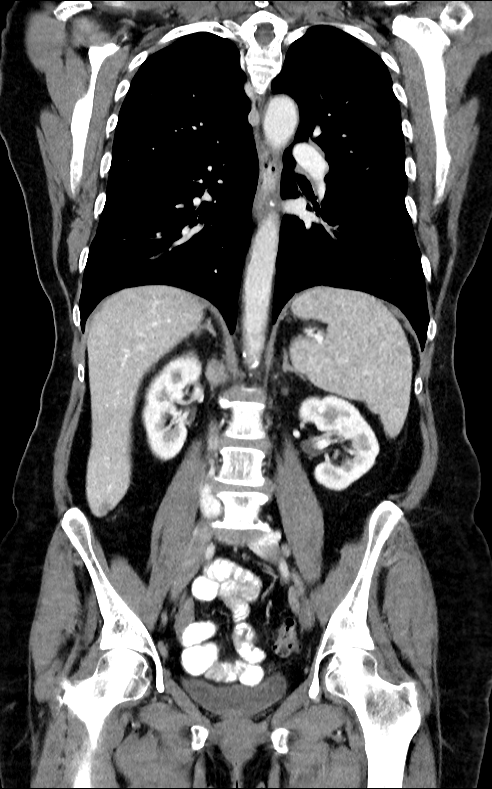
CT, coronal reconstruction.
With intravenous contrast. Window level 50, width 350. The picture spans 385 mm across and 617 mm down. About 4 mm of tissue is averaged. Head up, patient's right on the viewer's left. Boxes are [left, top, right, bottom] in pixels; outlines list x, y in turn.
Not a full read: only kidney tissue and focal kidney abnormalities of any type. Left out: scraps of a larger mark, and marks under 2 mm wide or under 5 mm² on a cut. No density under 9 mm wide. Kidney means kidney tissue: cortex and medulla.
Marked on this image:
Right kidney tissue: [143, 355, 202, 461]. Left kidney [298, 394, 382, 491].
No lesion is recorded in either kidney on this cut.